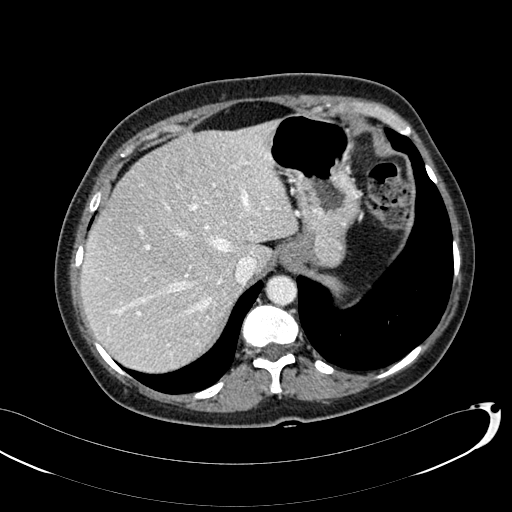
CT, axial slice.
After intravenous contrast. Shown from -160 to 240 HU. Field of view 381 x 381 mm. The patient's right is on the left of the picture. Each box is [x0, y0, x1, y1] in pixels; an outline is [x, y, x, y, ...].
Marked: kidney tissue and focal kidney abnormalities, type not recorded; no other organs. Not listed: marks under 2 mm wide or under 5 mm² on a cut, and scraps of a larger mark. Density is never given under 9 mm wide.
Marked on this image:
This slice is roughly 4 cm above the level of the kidneys and shows no kidney.